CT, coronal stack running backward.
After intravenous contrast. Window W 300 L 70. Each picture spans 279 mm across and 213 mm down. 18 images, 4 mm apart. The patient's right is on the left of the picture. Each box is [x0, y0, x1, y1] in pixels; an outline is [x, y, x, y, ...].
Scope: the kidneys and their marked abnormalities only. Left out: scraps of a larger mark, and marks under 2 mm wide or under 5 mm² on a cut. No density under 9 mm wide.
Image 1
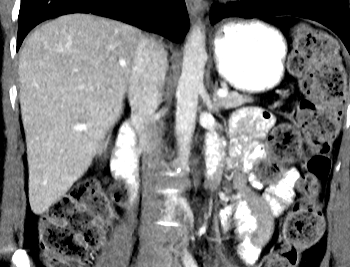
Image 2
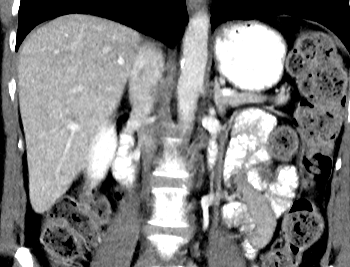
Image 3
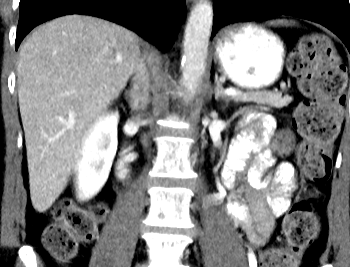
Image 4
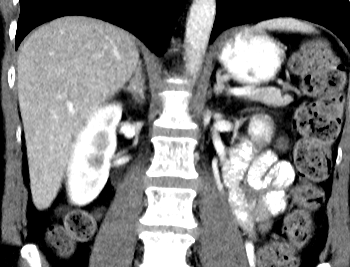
The right kidney comes into view on image 2. The left kidney comes into view on image 4. Images 1 to 4: no focal abnormality recorded.
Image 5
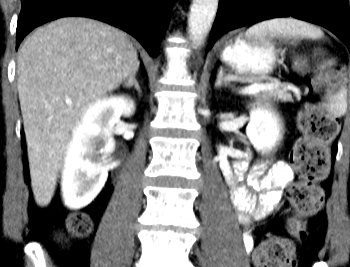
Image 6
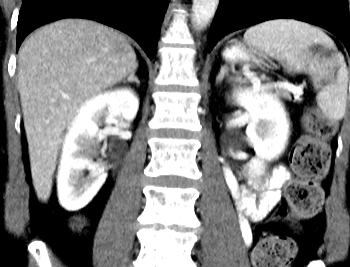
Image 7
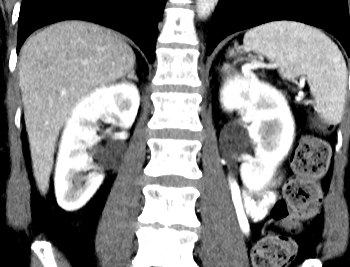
Image 6: right kidney [55, 86, 141, 213] and left kidney [230, 86, 293, 183]. Images 5 to 7: no focal abnormality recorded.
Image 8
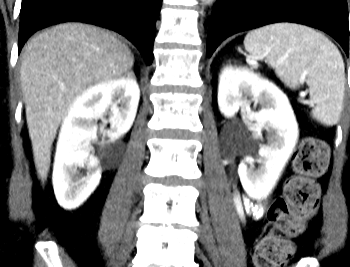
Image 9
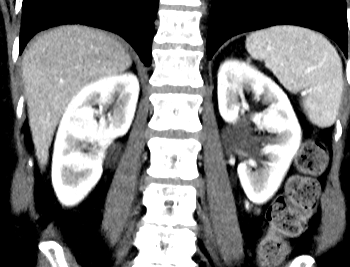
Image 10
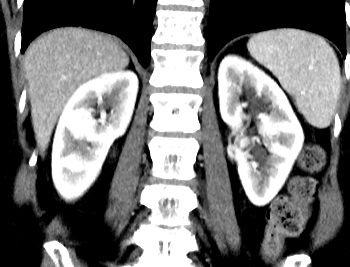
Image 10: right kidney [49, 69, 141, 202] and left kidney [216, 52, 306, 208]. Images 8 to 10: no focal abnormality recorded.
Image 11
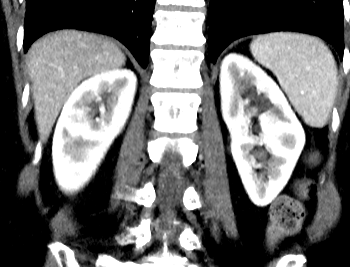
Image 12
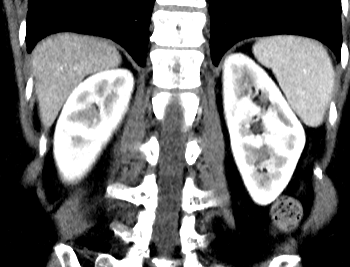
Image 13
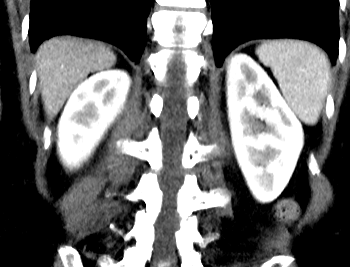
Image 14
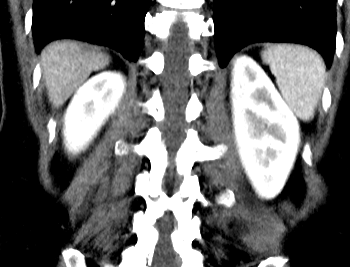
Image 13: right kidney [55, 68, 133, 171] and left kidney [224, 51, 305, 204]. Images 11 to 14: no focal abnormality recorded.
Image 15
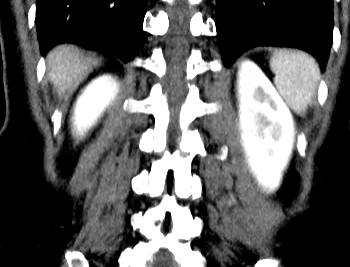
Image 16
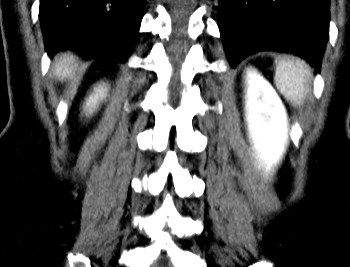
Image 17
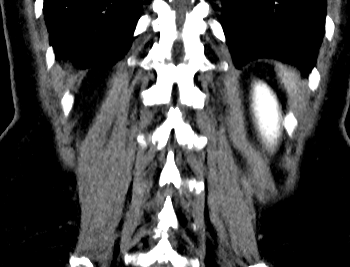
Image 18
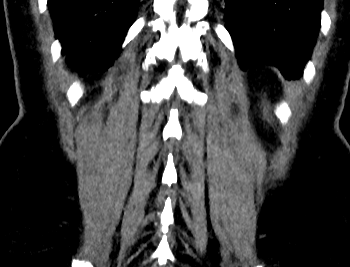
Image 15: right kidney [69, 73, 121, 136] and left kidney [235, 60, 297, 193]. No focal abnormality is marked on images 15 to 18. Right kidney: last seen on image 16. Left kidney: last seen on image 17.
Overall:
The right kidney measures about 12.5 cm from pole to pole (tissue volume about 160 mL), with no marked focal abnormalities.
Left kidney: about 12.5 cm long, about 170 mL of kidney tissue, no marked focal abnormalities.